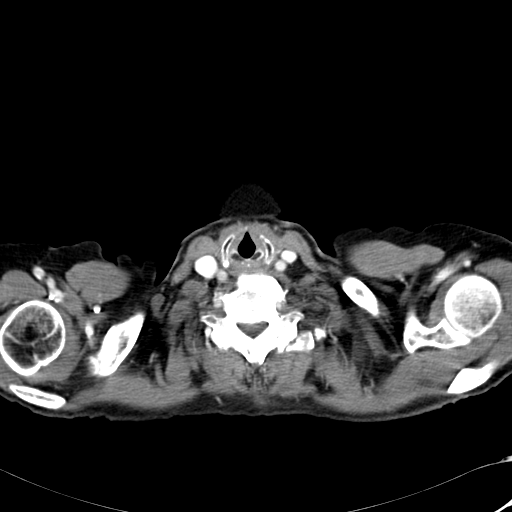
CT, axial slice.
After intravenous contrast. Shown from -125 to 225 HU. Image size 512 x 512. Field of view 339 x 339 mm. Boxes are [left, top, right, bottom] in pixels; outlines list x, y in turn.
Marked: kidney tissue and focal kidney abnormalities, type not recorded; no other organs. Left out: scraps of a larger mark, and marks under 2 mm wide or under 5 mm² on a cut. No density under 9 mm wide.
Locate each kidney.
The slice lies above the level of the kidney, by roughly 28 cm; no kidney tissue is cut.
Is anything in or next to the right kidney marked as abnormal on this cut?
No.
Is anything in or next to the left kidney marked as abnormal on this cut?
No.